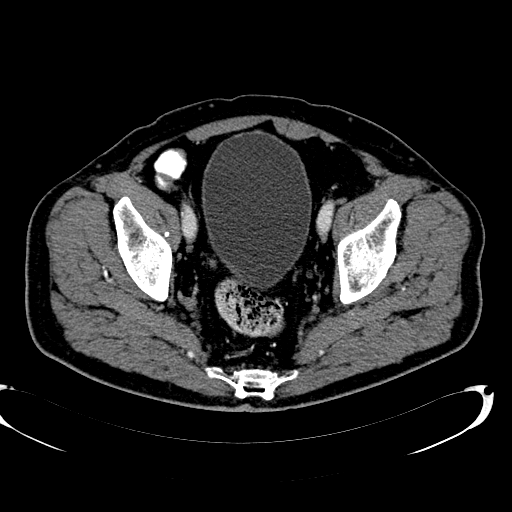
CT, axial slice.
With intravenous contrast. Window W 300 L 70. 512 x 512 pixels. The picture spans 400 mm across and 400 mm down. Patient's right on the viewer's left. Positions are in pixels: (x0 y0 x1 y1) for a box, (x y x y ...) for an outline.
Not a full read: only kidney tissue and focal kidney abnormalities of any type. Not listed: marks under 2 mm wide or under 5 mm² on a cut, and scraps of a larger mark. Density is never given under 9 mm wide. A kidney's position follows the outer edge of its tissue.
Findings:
This slice is about 13 cm below the level of the kidney and shows no kidney.